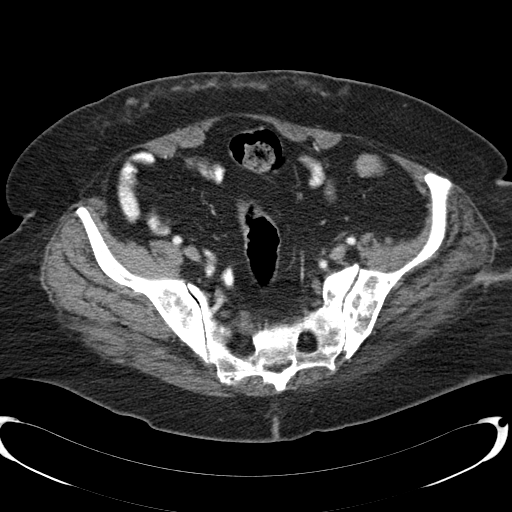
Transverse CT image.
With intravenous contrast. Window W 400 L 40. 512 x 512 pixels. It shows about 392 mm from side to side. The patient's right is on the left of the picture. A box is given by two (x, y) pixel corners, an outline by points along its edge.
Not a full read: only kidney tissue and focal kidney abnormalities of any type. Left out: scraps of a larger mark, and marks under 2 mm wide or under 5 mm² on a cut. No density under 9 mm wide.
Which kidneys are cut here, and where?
No kidney is on this slice, which lies roughly 11 cm below the level of the kidneys.
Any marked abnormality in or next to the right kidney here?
No.
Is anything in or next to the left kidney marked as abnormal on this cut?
No.